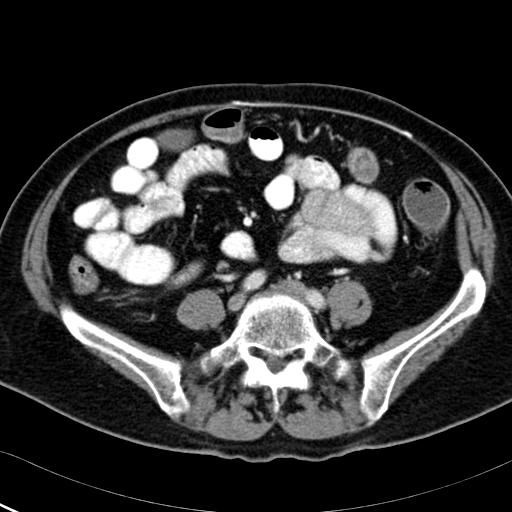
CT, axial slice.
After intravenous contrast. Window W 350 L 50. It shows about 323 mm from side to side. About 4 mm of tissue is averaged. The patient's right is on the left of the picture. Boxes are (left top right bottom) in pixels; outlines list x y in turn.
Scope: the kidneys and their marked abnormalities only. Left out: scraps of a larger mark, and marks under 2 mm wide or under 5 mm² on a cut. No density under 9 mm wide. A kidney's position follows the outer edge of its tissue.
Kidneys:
No kidney is on this slice, which lies roughly 4 cm below the level of the kidneys.